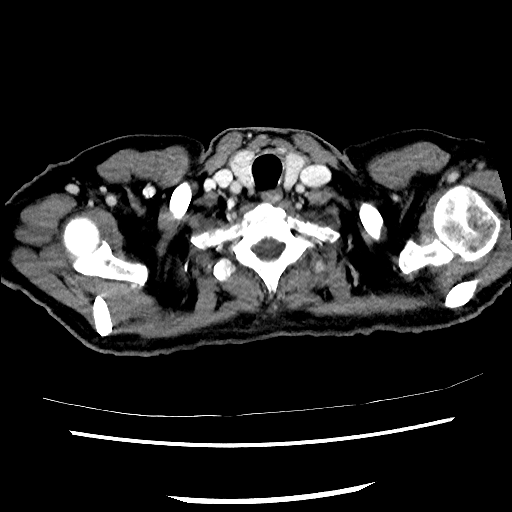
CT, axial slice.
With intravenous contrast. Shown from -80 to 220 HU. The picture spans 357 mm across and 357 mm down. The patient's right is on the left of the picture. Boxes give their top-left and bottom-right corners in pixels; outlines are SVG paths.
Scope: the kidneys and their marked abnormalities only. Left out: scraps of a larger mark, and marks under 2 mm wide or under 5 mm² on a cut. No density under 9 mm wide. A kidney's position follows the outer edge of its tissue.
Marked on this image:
The slice lies above the level of the kidneys, by about 26 cm; no kidney tissue is cut.